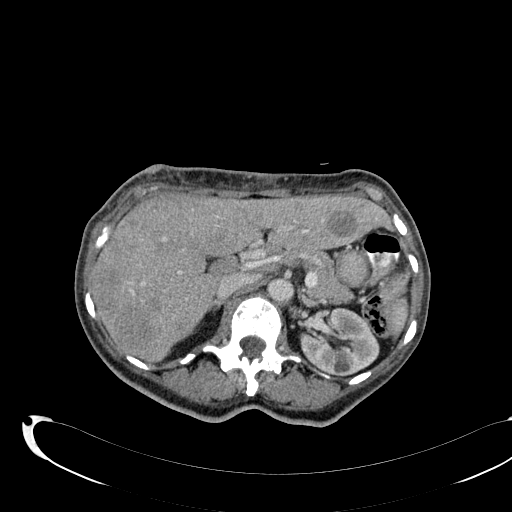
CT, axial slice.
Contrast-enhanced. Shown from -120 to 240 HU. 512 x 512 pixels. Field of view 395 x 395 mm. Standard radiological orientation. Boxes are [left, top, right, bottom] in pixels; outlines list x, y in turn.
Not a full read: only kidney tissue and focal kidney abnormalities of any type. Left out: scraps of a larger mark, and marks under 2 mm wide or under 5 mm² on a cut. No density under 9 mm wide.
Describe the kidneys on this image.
This cut lies at the very end of the right kidney. Left kidney tissue: outline [334, 309, 342, 309, 357, 315, 366, 324, 378, 342, 378, 356, 360, 370, 345, 376, 341, 376, 340, 373, 346, 372, 350, 368, 349, 364, 344, 359, 339, 359, 336, 361, 334, 365, 334, 369, 336, 374, 327, 373, 315, 366, 301, 350, 301, 338, 305, 334, 309, 334, 319, 340, 324, 340, 328, 347, 336, 350, 343, 348, 345, 349, 350, 346, 349, 340, 351, 336, 340, 328, 333, 328, 331, 311], cut through its middle third.
Lesion of the left kidney, posterior part, 12 mm, at [333, 358, 351, 374]; average density 10 HU, close to water in density.